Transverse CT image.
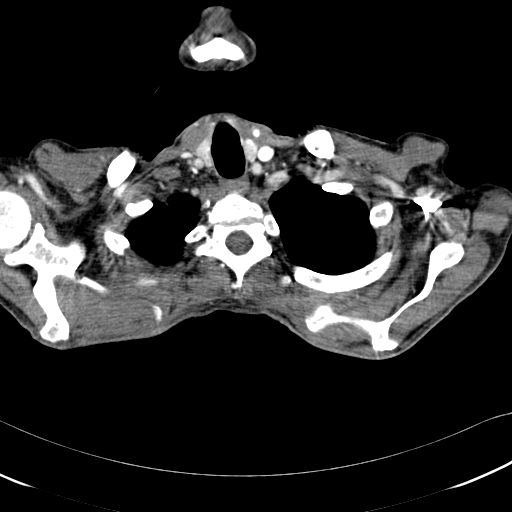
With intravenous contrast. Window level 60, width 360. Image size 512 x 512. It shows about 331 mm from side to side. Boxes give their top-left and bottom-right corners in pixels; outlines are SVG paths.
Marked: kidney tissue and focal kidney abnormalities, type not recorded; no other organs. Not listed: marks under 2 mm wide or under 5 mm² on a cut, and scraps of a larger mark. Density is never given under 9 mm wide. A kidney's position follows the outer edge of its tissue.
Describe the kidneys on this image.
This slice is roughly 22 cm above the level of the kidneys and shows no kidney.